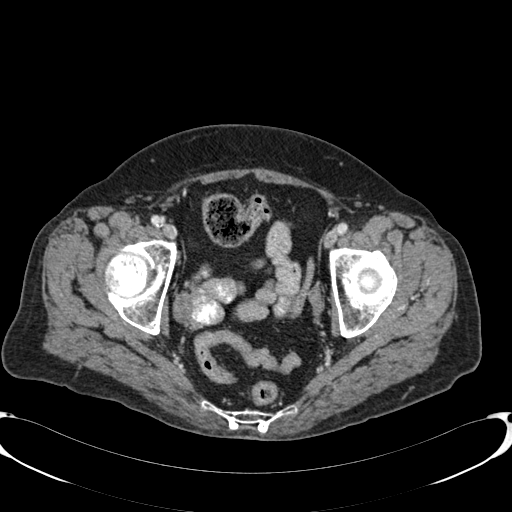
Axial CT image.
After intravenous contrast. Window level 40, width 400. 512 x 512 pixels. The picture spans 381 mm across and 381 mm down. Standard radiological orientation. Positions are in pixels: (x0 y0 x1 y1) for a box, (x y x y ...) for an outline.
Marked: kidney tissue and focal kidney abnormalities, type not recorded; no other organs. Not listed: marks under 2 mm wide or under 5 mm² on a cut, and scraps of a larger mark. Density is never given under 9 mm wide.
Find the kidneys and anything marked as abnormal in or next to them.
This slice is roughly 11 cm below the level of the kidney and shows no kidney.